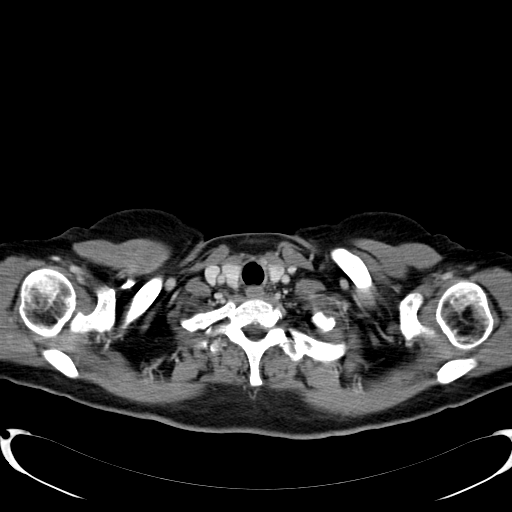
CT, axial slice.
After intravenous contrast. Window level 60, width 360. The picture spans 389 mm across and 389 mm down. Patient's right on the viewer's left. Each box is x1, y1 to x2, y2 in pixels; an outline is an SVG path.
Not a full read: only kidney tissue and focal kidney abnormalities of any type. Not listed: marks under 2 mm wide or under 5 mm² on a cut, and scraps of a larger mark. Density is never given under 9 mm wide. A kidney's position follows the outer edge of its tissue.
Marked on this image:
The slice lies above the level of the kidneys, by roughly 25 cm; no kidney tissue is cut.